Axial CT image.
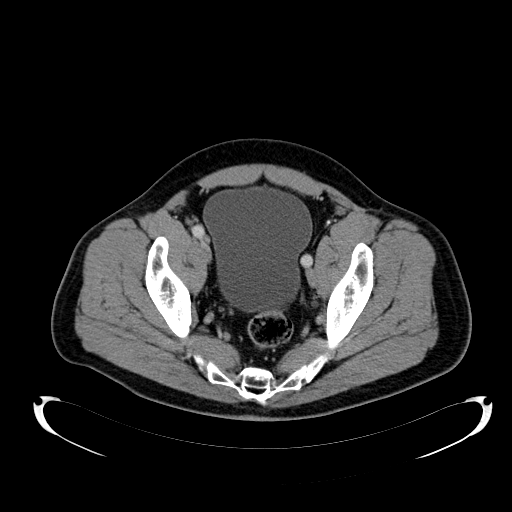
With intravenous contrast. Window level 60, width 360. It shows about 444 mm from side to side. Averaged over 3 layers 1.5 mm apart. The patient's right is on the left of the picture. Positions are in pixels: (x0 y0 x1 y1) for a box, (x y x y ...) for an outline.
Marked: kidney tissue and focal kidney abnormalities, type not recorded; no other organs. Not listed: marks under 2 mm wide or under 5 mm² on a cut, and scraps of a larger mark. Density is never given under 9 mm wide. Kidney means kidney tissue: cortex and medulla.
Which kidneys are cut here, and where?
The slice lies below the level of the kidneys, by about 12 cm; no kidney tissue is cut.
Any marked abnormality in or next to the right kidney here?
No.
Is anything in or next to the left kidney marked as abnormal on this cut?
No.